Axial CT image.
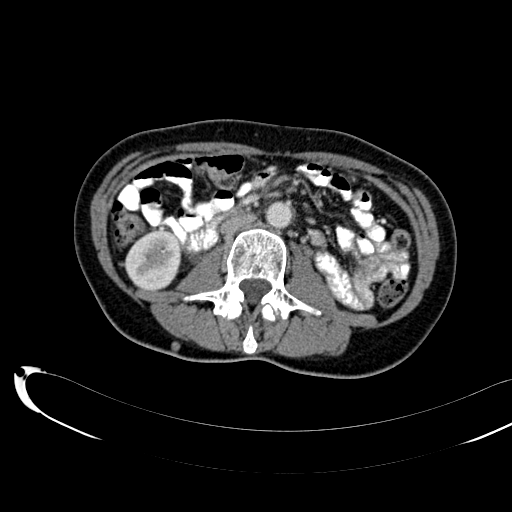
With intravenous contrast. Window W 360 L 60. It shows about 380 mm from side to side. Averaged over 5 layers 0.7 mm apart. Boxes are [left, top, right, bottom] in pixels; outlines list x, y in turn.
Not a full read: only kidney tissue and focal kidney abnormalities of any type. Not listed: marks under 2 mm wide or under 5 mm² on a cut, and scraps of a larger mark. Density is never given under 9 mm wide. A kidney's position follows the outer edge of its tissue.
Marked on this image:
Right kidney [123, 229, 183, 293], cut through its lower third. No left kidney on this image.
No focal lesion is recorded in the right kidney on this cut.